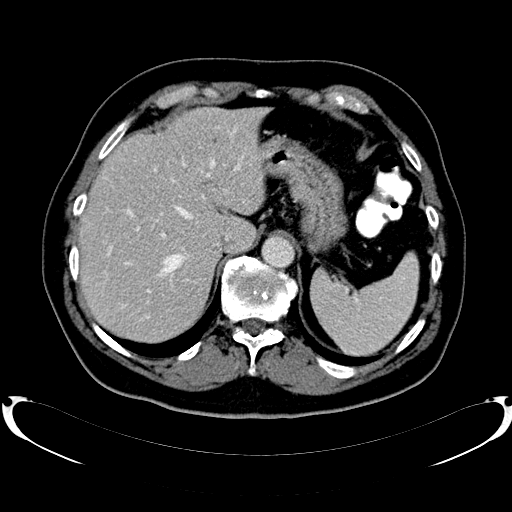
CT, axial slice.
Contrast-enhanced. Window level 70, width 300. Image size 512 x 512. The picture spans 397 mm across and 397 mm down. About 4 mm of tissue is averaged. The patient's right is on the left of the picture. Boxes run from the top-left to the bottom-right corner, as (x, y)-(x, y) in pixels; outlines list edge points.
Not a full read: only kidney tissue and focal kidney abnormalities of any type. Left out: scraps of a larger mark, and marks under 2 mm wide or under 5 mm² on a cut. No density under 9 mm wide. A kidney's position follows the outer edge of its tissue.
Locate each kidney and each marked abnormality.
This slice is about 4 cm above the level of the kidneys and shows no kidney.